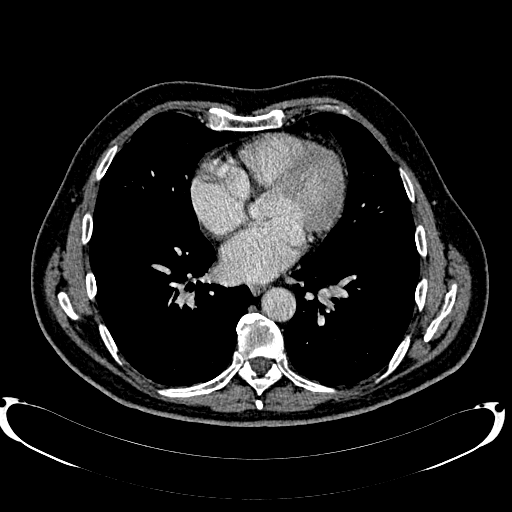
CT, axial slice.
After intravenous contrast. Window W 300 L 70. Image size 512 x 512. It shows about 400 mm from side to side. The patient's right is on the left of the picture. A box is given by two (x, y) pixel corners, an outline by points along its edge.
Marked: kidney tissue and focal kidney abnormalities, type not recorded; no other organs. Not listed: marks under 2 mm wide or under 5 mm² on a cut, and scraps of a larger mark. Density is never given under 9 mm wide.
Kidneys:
No kidney is on this slice, which lies roughly 9 cm above the level of the kidneys.